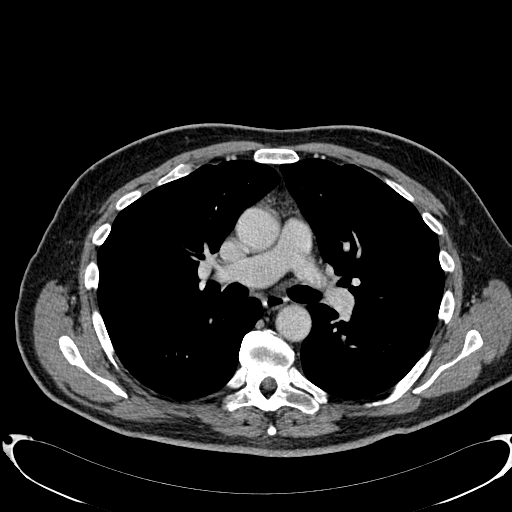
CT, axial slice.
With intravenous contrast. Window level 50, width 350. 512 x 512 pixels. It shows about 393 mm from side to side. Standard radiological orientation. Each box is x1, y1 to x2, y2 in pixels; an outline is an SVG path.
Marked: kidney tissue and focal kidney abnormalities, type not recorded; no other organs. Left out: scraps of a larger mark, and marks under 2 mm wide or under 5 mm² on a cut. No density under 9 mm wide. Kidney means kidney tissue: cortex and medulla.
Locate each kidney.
The slice lies above the level of the kidneys, by roughly 18 cm; no kidney tissue is cut.
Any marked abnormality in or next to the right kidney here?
No.
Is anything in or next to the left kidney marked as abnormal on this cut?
No.